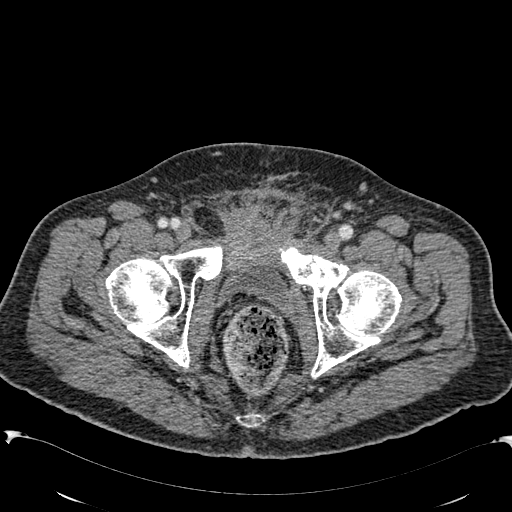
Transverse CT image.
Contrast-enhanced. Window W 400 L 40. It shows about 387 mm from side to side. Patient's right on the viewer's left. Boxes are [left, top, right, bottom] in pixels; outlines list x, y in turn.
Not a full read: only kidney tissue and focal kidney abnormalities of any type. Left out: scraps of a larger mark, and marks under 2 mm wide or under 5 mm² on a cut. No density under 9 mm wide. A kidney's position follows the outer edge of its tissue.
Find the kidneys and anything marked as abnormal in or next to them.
No kidney is on this slice, which lies roughly 18 cm below the level of the kidneys.